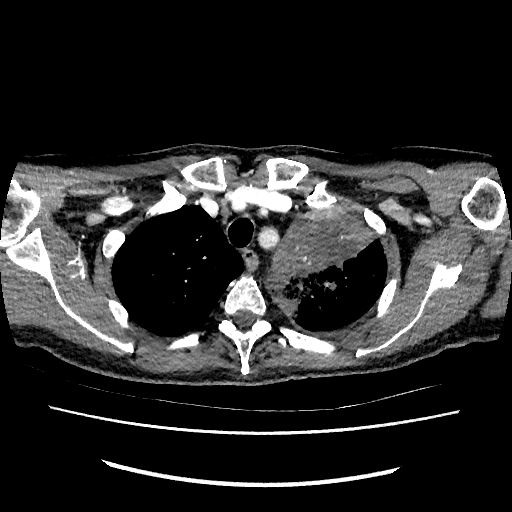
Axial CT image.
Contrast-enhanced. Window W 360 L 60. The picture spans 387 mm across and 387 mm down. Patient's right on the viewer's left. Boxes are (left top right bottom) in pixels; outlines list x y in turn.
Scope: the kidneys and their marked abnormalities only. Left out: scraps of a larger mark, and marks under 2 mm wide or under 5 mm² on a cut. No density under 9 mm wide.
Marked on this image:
This slice is about 24 cm above the level of the kidney and shows no kidney.